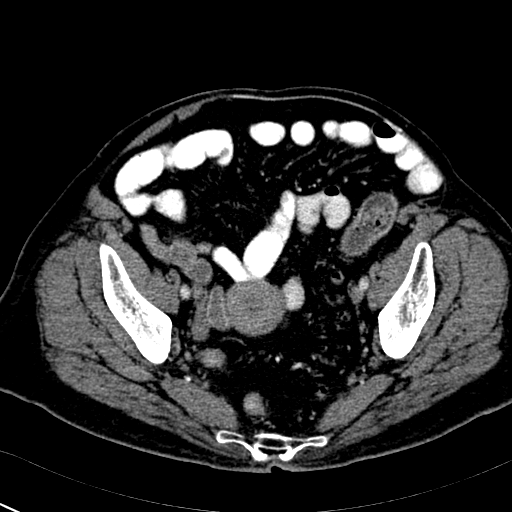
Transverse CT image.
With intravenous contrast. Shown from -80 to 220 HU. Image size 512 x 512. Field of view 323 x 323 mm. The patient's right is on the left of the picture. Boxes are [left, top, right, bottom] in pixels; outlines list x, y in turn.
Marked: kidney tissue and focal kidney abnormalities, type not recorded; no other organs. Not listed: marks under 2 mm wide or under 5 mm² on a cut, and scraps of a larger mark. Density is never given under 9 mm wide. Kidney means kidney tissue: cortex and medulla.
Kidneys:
No kidney is on this slice, which lies about 11 cm below the level of the kidneys.